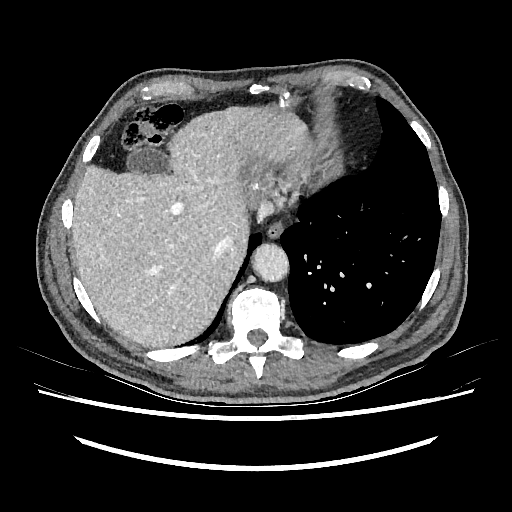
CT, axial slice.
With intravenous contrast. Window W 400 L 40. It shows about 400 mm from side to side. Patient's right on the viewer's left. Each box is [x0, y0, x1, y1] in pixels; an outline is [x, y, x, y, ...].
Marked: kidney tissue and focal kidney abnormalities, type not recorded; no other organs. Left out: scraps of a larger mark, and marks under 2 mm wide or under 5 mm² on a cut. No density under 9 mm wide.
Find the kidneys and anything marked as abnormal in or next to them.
No kidney is on this slice, which lies roughly 4 cm above the level of the kidneys.